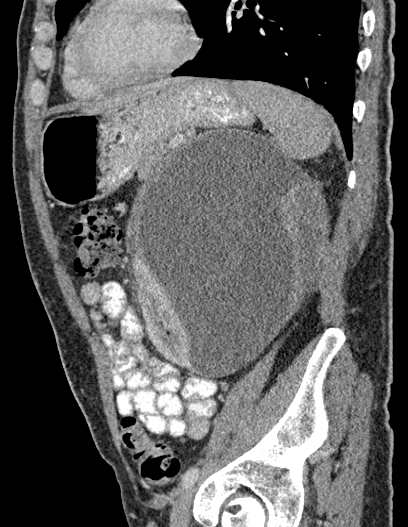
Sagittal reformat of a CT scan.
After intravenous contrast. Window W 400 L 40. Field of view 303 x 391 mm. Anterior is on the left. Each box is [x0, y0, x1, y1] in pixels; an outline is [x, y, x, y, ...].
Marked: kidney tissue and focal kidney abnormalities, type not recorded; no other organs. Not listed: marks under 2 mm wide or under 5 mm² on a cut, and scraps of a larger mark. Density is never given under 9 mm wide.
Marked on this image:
Left kidney tissue: in two parts, outline [128, 239, 132, 247, 143, 257, 145, 268, 151, 272, 156, 278, 158, 287, 172, 306, 177, 320, 181, 323, 180, 326, 183, 329, 183, 332, 185, 333, 184, 336, 186, 339, 186, 344, 189, 349, 187, 356, 192, 371, 178, 366, 162, 355, 150, 339, 135, 275, 127, 254] and outline [293, 165, 324, 192, 327, 241, 326, 252, 309, 282, 297, 311, 293, 317, 289, 317, 288, 312, 293, 307, 292, 299, 299, 291, 300, 288, 293, 281, 296, 266, 296, 257, 292, 248, 291, 237, 284, 223, 281, 202, 295, 186, 293, 180, 295, 169].
The left kidney has a lesion of 184 by 133 mm, outline [216, 129, 243, 130, 256, 133, 260, 136, 265, 137, 274, 142, 274, 149, 291, 162, 295, 168, 293, 177, 295, 187, 282, 202, 281, 207, 284, 222, 291, 236, 292, 246, 296, 256, 296, 268, 293, 280, 301, 288, 292, 300, 293, 308, 288, 314, 291, 318, 290, 321, 285, 324, 284, 328, 268, 345, 259, 357, 246, 366, 238, 369, 234, 373, 227, 376, 204, 376, 193, 372, 190, 367, 187, 357, 188, 349, 184, 338, 184, 334, 182, 332, 183, 330, 179, 327, 181, 324, 176, 320, 173, 309, 157, 287, 156, 279, 145, 269, 143, 259, 131, 247, 127, 236, 134, 202, 142, 188, 158, 172, 161, 159, 165, 151, 173, 146, 186, 141, 191, 137]; mean about 15 HU, lower than the kidney tissue beside it (about 65 HU).